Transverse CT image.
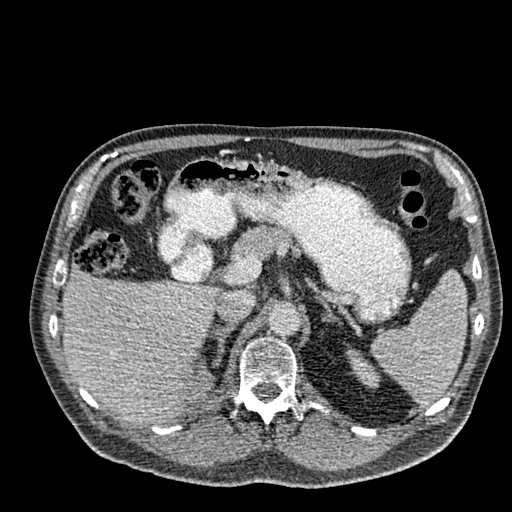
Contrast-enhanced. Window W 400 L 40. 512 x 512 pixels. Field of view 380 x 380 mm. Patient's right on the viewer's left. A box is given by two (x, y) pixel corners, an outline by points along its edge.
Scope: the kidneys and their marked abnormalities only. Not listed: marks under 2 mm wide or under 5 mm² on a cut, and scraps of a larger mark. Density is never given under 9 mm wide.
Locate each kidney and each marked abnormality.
No right kidney on this image. The left renal parenchyma is at (347, 349)-(380, 389), at the level of its upper pole.
No focal lesion is recorded in the left kidney on this cut.